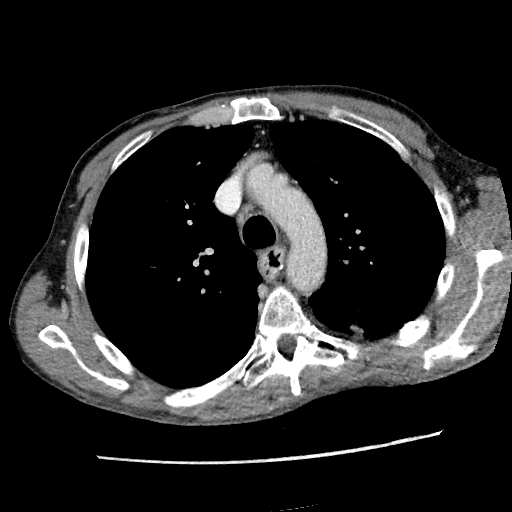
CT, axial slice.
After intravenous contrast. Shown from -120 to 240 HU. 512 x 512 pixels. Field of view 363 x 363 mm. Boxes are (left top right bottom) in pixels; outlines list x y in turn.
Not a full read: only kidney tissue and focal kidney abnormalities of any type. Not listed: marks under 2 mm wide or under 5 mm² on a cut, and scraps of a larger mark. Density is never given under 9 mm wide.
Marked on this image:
This slice is about 15 cm above the level of the kidneys and shows no kidney.